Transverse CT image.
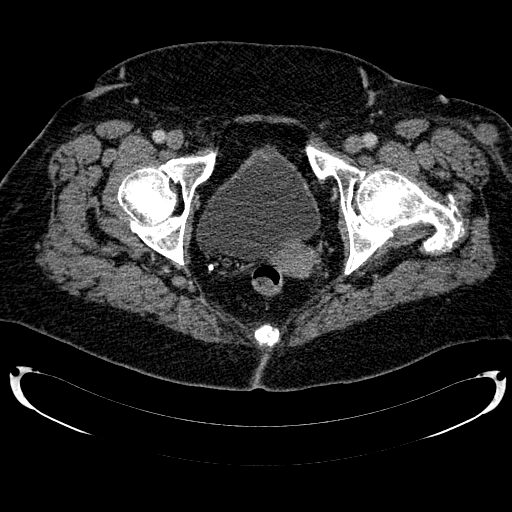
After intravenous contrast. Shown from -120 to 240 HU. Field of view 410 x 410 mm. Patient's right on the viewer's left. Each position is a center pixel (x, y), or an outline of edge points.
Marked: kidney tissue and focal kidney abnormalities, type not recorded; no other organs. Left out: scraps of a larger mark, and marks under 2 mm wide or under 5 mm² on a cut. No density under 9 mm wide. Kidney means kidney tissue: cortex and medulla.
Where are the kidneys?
This slice is about 15 cm below the level of the kidney and shows no kidney.
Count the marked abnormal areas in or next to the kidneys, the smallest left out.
None.